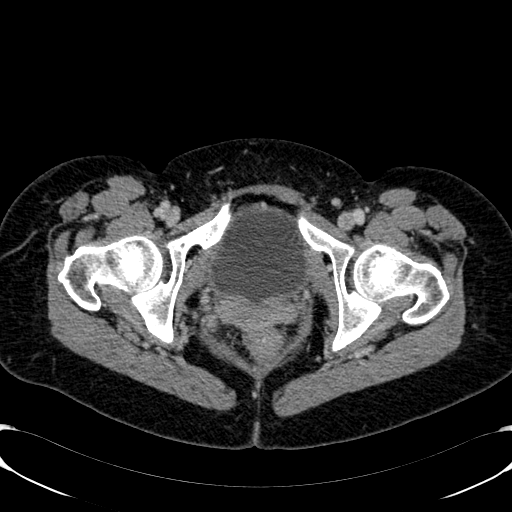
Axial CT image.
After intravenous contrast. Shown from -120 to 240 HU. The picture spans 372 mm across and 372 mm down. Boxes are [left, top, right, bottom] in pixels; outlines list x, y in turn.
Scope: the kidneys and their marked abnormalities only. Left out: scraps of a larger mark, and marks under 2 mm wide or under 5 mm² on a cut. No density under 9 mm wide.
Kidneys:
The slice lies below the level of the kidneys, by roughly 16 cm; no kidney tissue is cut.